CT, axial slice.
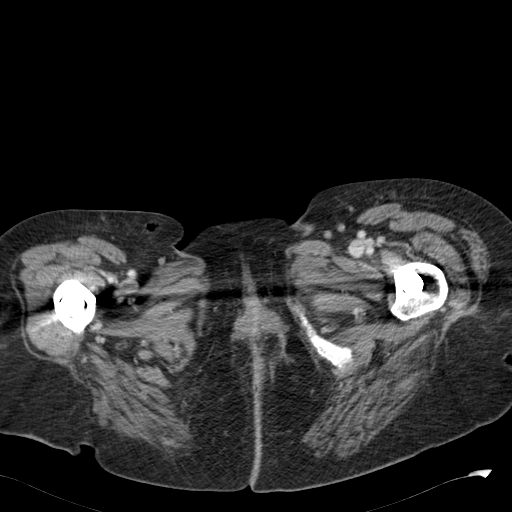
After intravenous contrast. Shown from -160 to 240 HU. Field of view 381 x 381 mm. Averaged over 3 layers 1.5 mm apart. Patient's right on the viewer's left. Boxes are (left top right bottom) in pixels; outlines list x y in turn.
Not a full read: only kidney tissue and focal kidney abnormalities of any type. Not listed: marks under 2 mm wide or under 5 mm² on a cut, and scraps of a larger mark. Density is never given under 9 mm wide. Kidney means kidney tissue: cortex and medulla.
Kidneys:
The slice lies below the level of the kidneys, by roughly 21 cm; no kidney tissue is cut.